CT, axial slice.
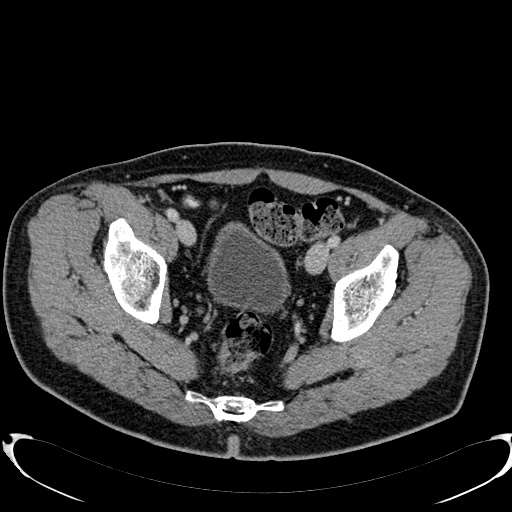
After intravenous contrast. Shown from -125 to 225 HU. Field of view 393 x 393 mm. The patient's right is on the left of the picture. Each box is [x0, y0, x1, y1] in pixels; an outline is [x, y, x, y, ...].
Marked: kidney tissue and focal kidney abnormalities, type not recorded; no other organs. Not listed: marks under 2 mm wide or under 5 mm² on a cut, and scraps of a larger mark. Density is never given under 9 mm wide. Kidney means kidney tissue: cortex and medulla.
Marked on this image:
No kidney is on this slice, which lies roughly 13 cm below the level of the kidneys.